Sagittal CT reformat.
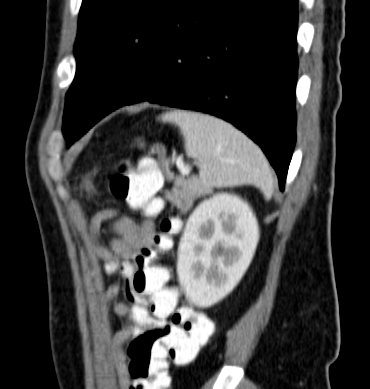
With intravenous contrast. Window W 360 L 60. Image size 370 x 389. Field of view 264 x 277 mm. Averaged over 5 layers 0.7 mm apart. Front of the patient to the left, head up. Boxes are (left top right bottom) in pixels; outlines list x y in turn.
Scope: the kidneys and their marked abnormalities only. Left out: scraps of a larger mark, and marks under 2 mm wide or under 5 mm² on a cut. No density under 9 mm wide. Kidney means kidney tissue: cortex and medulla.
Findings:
The left renal parenchyma is at (175 191 262 310).
No focal abnormality is marked in the left kidney on this image.